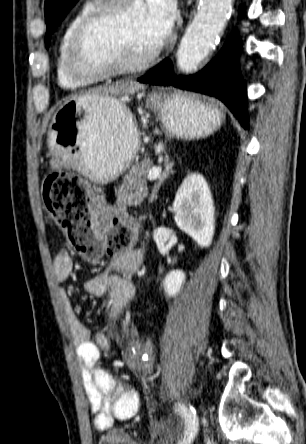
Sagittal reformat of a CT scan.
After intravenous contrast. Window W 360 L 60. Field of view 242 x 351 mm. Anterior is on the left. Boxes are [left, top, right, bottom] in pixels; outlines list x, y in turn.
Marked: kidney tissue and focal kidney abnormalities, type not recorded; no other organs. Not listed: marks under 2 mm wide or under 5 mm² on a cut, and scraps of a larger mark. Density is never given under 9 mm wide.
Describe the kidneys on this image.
Left kidney tissue: in two parts, outline [173, 269, 180, 269, 182, 271, 184, 271, 186, 273, 186, 279, 184, 286, 181, 289, 180, 292, 174, 298, 169, 298, 163, 290, 162, 279, 169, 271, 171, 271] and outline [191, 173, 200, 174, 208, 181, 210, 191, 213, 196, 215, 207, 215, 233, 211, 244, 207, 247, 201, 247, 197, 245, 188, 235, 176, 226, 175, 220, 173, 218, 172, 205, 176, 192, 186, 176].
No focal lesion is recorded in the left kidney on this cut.